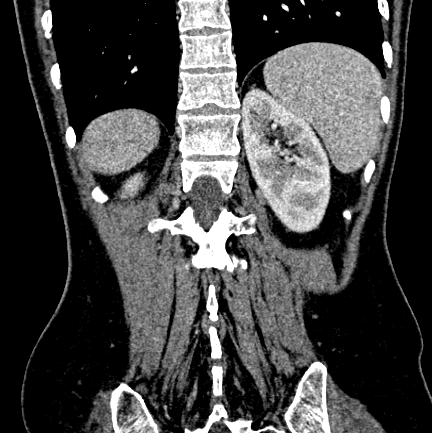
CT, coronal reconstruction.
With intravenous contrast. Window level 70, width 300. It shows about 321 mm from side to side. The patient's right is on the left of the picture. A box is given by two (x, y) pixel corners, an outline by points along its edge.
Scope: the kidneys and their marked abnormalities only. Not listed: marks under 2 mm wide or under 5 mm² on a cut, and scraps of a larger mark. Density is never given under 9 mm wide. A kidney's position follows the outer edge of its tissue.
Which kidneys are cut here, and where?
Right kidney (120, 171)-(147, 197). Left kidney tissue: (240, 87)-(333, 234).
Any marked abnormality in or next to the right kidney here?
No. No focal abnormality is marked in the right kidney on this image.
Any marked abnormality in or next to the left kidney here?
No. No focal abnormality is recorded in the left kidney on this cut.